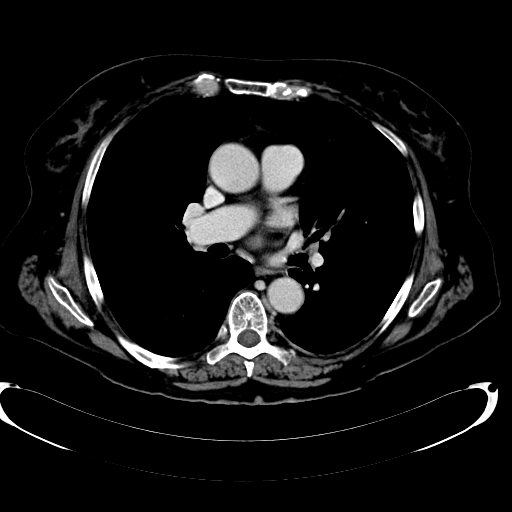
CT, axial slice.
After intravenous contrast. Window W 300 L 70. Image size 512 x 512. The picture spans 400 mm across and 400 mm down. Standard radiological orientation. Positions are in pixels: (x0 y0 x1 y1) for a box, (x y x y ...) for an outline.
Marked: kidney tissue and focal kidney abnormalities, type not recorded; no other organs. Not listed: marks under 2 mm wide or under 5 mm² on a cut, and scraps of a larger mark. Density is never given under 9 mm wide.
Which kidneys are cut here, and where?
No kidney is on this slice, which lies roughly 15 cm above the level of the kidneys.
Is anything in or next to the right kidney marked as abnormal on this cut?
No.
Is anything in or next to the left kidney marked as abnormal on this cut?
No.